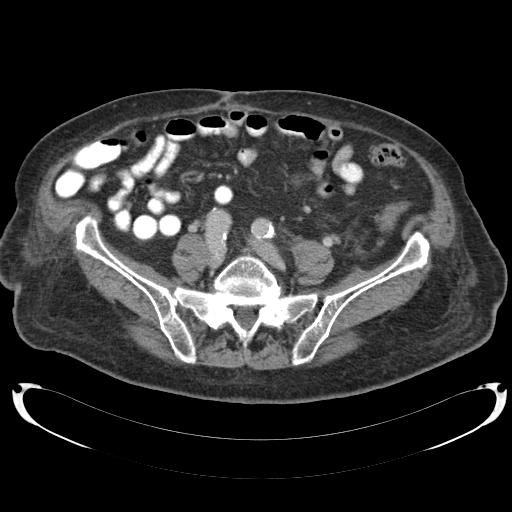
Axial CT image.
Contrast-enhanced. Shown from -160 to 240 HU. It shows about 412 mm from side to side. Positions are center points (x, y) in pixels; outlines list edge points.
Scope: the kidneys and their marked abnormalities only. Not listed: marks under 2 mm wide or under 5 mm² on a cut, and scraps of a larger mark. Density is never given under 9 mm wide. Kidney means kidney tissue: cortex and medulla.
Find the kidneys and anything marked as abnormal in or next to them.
The slice lies below the level of the kidneys, by roughly 5 cm; no kidney tissue is cut.